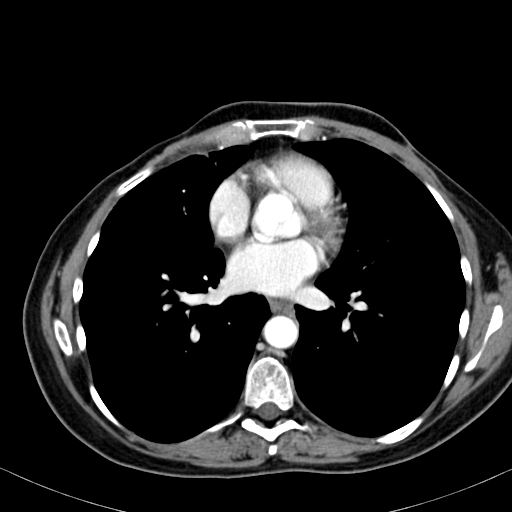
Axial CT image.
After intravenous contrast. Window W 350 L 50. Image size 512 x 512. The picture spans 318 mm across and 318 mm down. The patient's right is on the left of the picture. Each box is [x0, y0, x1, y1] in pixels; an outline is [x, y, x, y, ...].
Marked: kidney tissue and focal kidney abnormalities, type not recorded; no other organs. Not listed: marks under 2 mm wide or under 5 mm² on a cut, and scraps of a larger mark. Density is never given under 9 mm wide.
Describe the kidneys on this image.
No kidney is on this slice, which lies about 11 cm above the level of the kidneys.